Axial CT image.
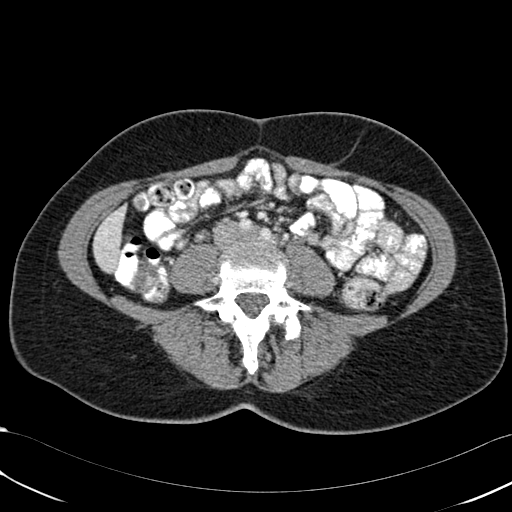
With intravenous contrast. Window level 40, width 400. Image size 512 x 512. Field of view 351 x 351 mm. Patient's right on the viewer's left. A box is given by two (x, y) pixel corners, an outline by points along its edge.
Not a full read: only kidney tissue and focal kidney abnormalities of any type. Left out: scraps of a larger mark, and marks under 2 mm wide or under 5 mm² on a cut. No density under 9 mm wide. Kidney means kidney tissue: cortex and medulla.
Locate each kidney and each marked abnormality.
No kidney is on this slice, which lies less than 3 cm below the level of the kidneys.